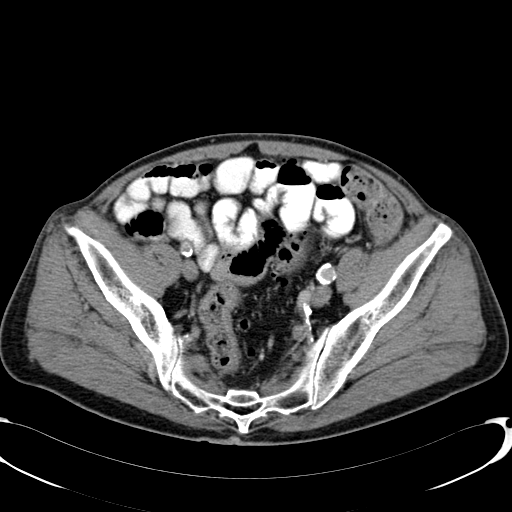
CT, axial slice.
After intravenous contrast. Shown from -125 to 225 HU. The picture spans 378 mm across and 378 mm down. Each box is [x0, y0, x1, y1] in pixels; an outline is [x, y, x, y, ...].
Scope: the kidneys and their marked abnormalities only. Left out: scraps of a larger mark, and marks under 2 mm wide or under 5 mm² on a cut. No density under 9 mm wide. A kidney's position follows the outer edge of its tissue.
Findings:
This slice is roughly 7 cm below the level of the kidneys and shows no kidney.